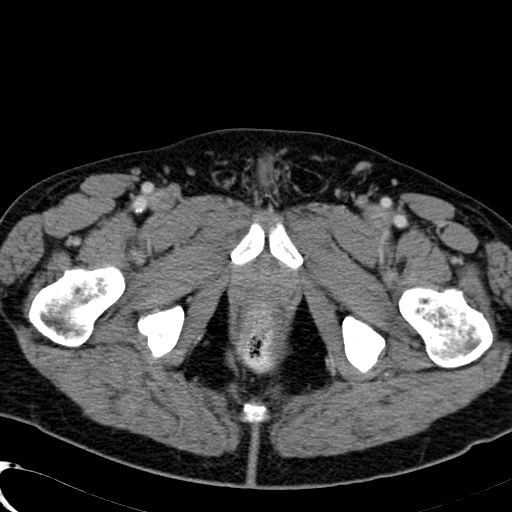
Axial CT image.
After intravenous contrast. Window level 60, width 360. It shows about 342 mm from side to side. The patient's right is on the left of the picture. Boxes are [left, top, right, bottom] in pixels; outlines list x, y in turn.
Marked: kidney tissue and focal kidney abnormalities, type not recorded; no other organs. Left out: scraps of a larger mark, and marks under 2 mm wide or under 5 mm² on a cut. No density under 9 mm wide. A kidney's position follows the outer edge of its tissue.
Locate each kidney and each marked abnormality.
No kidney is on this slice, which lies about 18 cm below the level of the kidneys.